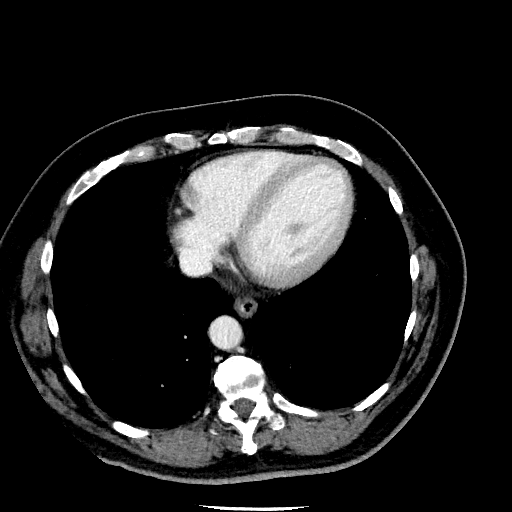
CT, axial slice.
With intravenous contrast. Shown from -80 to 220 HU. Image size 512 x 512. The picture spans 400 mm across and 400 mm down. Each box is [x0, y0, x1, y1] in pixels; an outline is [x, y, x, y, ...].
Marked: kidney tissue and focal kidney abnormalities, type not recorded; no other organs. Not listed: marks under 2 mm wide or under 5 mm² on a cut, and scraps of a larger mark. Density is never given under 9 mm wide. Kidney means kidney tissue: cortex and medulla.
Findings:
No kidney is on this slice, which lies roughly 4 cm above the level of the kidney.